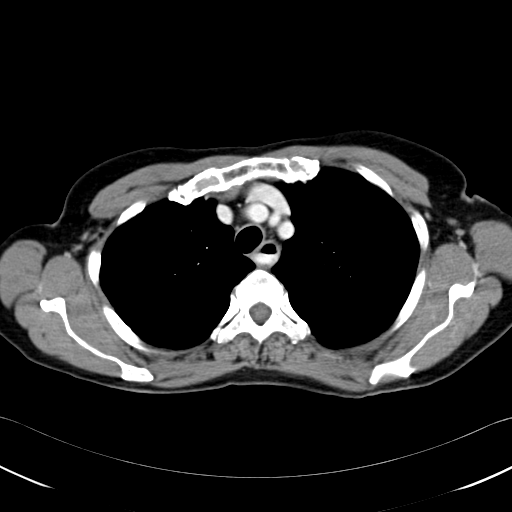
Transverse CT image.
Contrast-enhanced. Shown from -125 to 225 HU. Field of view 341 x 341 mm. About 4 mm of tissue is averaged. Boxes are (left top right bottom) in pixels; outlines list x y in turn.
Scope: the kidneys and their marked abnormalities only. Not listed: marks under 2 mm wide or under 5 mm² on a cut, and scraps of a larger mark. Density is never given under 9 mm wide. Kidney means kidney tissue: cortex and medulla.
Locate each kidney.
This slice is about 18 cm above the level of the kidneys and shows no kidney.
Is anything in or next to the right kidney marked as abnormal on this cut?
No.
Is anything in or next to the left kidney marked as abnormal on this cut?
No.